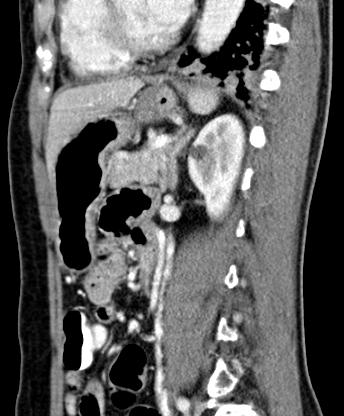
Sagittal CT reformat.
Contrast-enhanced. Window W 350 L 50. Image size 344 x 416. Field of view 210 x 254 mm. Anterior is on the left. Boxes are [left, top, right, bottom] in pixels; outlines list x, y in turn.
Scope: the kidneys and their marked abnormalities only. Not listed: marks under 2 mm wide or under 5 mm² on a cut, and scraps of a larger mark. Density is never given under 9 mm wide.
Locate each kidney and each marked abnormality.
Left kidney tissue: outline [222, 115, 232, 116, 241, 124, 244, 134, 243, 143, 245, 148, 242, 152, 242, 164, 239, 169, 237, 180, 234, 185, 231, 200, 228, 207, 225, 213, 220, 217, 212, 217, 206, 209, 205, 198, 195, 186, 189, 174, 188, 158, 191, 157, 197, 161, 199, 161, 211, 153, 204, 145, 199, 144, 194, 146, 194, 142, 198, 134, 208, 122].
The left kidney has a focal abnormality of 14 by 10 mm, anterior part, at [187, 143, 212, 162]; about 20 HU inside, hypodense to the adjacent parenchyma (125 HU).